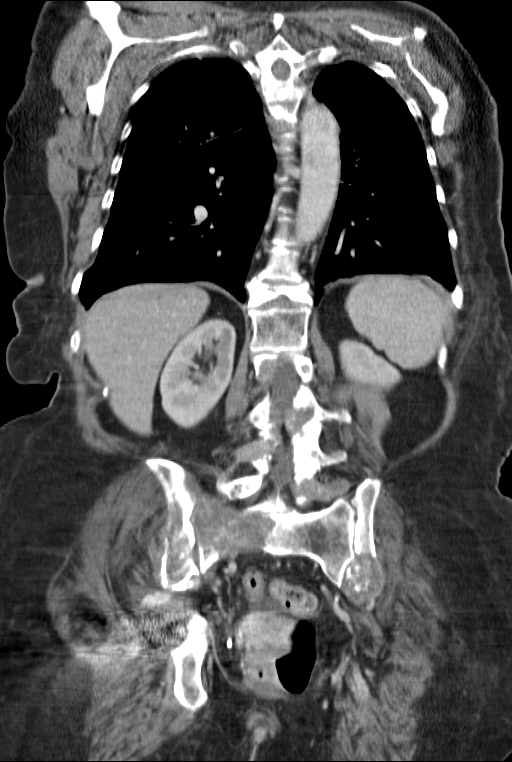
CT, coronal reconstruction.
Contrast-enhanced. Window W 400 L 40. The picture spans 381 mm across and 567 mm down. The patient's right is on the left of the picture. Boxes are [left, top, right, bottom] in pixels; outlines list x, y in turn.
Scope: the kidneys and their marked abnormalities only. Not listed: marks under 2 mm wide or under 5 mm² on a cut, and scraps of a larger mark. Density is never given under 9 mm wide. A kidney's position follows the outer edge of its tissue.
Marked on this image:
Right kidney tissue: [158, 317, 238, 429]. Left kidney tissue: [338, 338, 402, 391].
No focal abnormality is marked in either kidney on this image.